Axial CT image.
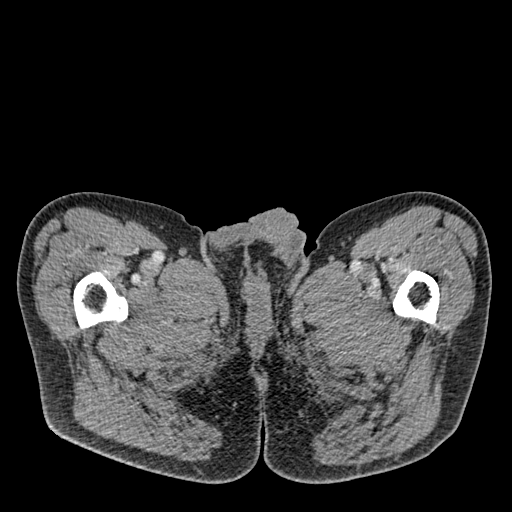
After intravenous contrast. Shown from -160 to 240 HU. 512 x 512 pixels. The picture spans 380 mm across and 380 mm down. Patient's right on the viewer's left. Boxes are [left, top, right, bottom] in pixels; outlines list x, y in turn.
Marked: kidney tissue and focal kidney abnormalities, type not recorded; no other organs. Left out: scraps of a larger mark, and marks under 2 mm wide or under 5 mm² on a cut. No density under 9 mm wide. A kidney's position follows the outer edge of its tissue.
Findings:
The slice lies below the level of the kidney, by roughly 24 cm; no kidney tissue is cut.